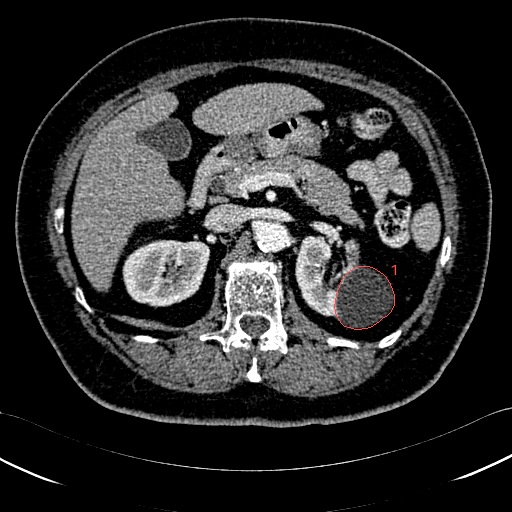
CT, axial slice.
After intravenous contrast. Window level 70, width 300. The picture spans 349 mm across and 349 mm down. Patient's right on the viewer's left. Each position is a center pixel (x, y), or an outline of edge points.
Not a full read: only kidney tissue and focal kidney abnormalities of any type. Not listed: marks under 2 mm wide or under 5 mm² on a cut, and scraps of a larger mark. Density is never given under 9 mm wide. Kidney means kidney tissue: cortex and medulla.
Right kidney tissue: outline (157, 241) (201, 242) (202, 244) (207, 245) (210, 249) (210, 258) (208, 261) (207, 268) (205, 269) (204, 276) (202, 277) (200, 288) (196, 290) (188, 298) (183, 299) (182, 301) (177, 302) (175, 304) (164, 307) (155, 307) (150, 304) (142, 304) (141, 302) (135, 301) (132, 298) (131, 294) (128, 292) (128, 290) (126, 289) (125, 277) (123, 276) (126, 260) (134, 253) (136, 249) (140, 248) (141, 246) (150, 244) (151, 242), at the level of its upper pole. Left kidney tissue: in two parts, outline (307, 236) (314, 236) (316, 238) (321, 239) (330, 248) (331, 258) (327, 258) (327, 260) (321, 263) (326, 265) (324, 269) (324, 279) (326, 281) (327, 286) (329, 288) (340, 289) (336, 305) (337, 313) (339, 317) (338, 318) (323, 315) (321, 312) (316, 311) (305, 301) (302, 295) (302, 291) (299, 286) (298, 279) (296, 277) (296, 258) (298, 256) (298, 249) (301, 246) (302, 241) and outline (356, 253) (363, 256) (361, 256) (359, 258) (359, 261) (361, 264) (359, 265) (358, 269) (351, 272) (344, 279) (342, 276) (342, 269) (343, 267) (348, 266) (345, 264) (348, 264) (349, 263) (348, 261) (350, 259) (347, 257) (347, 254) (355, 254).
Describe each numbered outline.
1. 43 by 38 mm abnormality of the left kidney, posterolateral part, mean about 5 HU, close to water in density.